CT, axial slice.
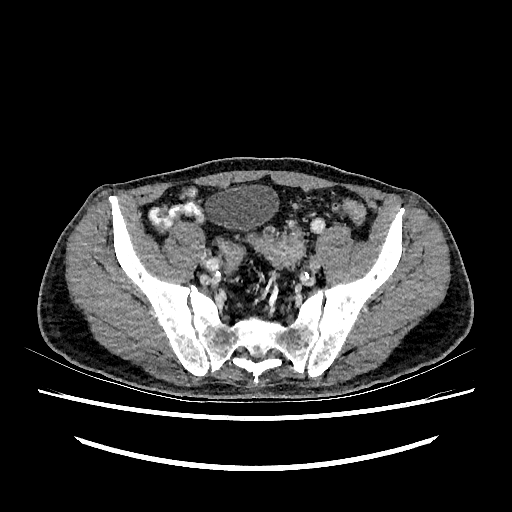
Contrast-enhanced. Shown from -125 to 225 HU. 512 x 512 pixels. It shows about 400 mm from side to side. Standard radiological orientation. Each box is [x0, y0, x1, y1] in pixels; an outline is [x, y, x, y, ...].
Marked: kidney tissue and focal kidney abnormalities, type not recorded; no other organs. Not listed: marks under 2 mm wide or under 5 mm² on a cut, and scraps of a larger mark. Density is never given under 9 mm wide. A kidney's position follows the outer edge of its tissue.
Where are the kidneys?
The slice lies below the level of the kidneys, by about 10 cm; no kidney tissue is cut.
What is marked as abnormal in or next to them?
None.